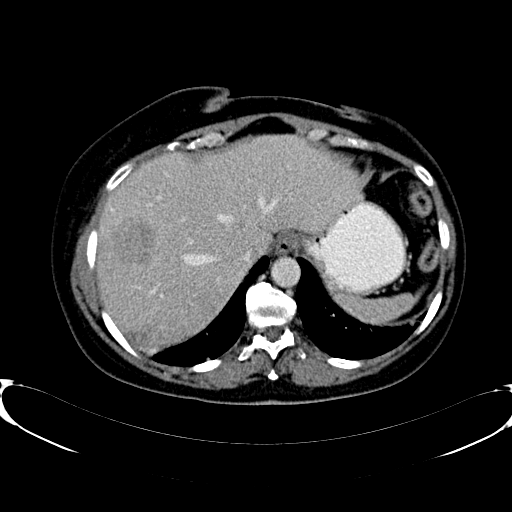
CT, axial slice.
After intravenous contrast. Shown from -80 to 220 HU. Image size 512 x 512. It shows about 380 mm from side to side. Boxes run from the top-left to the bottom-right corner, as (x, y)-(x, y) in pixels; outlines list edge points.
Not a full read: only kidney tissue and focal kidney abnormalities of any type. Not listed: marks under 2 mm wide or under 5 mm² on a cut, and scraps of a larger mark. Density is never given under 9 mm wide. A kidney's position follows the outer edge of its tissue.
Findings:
No kidney is on this slice, which lies less than 3 cm above the level of the kidneys.